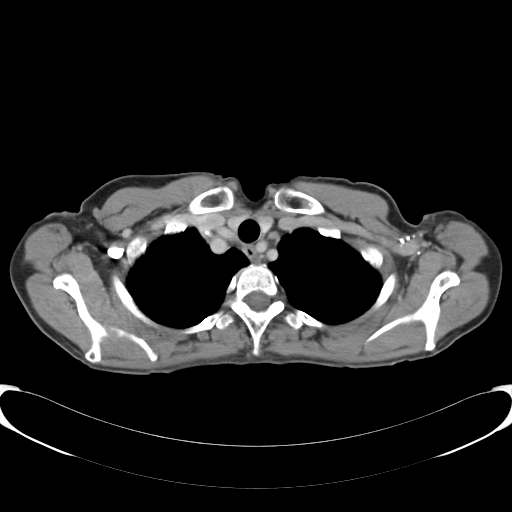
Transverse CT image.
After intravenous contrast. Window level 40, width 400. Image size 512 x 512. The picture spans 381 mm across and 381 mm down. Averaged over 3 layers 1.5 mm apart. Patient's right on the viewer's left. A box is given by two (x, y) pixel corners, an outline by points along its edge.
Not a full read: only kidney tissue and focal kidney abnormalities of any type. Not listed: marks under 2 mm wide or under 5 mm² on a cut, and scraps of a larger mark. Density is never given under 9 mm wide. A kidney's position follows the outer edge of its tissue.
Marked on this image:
This slice is about 22 cm above the level of the kidneys and shows no kidney.